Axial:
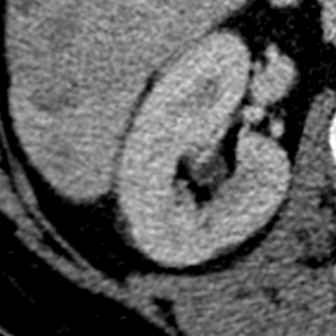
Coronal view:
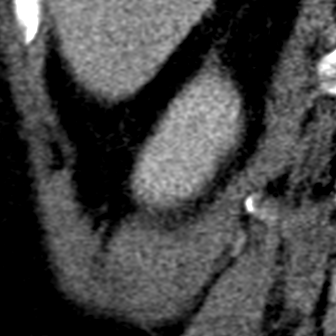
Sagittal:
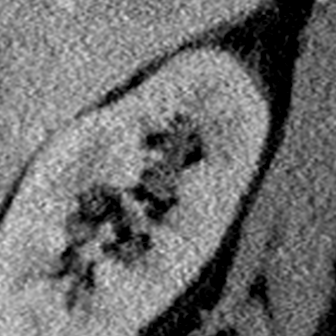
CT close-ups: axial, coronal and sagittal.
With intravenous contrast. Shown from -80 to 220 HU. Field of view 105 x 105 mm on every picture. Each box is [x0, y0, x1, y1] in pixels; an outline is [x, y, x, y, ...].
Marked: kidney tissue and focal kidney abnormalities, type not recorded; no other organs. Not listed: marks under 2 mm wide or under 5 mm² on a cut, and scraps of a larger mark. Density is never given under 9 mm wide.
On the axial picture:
Right kidney [117, 31, 293, 271].
The right kidney shows no marked lesion here.
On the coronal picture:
The right renal parenchyma is at [130, 70, 246, 210].
No lesion is recorded in the right kidney on this cut.
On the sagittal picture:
Right kidney [0, 45, 272, 335] (cut off by the picture's edge).
The right kidney shows no marked lesion here.